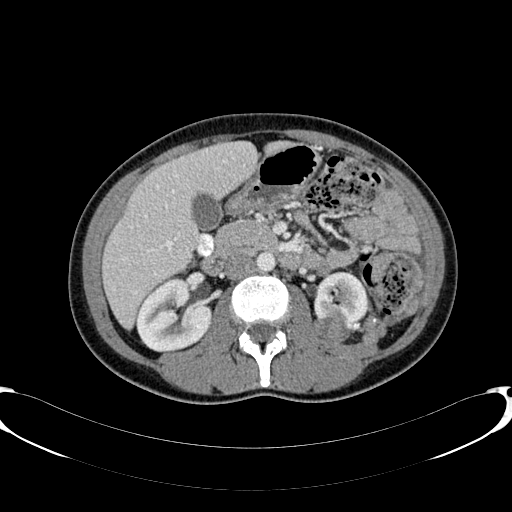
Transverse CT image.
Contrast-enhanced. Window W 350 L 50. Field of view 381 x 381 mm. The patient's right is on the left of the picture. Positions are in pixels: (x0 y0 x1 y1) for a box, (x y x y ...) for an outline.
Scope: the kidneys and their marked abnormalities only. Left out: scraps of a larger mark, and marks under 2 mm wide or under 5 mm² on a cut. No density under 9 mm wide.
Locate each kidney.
Right kidney tissue: (136 278 213 354); the slice crosses its mid portion. Left kidney tissue: outline (336 273 348 273 354 275 364 287 368 300 368 307 365 314 361 319 354 324 351 332 344 324 337 318 326 318 317 320 318 317 315 311 315 300 318 294 319 286 328 277).
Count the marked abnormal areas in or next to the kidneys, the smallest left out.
Two.
28 by 18 mm focal abnormality of the left kidney, posterior part, outline (325 318 338 318 340 319 349 330 349 337 343 341 338 343 333 343 328 339 320 336 314 329 314 322 317 320); attenuation near 55 HU, hypodense to the adjacent parenchyma (120 HU).
The left kidney has a focal abnormality of 24 by 18 mm, outline (370 310 375 311 376 317 380 320 380 322 386 329 385 335 381 339 376 340 375 342 366 341 362 338 362 335 366 330 366 328 364 324 367 316 369 315); about 65 HU inside, lower than the kidney tissue beside it (about 165 HU).
No focal abnormality is recorded in the right kidney on this cut.